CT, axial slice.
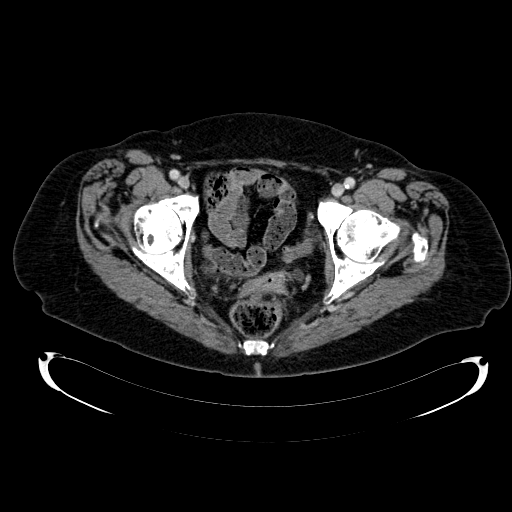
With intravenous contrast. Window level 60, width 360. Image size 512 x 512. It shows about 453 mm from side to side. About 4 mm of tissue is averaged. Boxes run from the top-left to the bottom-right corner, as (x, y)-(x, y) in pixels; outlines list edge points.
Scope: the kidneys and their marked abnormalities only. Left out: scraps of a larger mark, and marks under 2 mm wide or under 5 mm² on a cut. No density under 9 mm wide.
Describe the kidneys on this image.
This slice is about 15 cm below the level of the kidneys and shows no kidney.